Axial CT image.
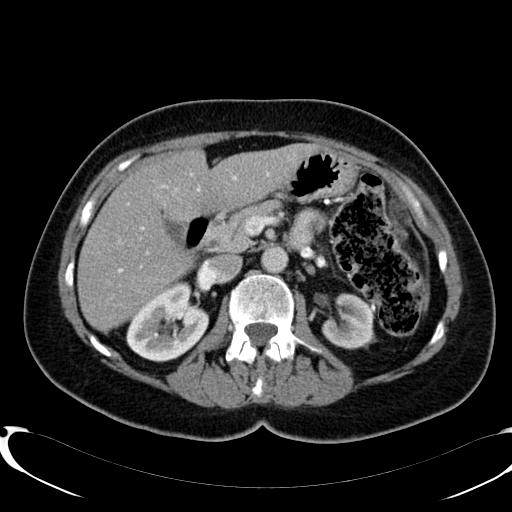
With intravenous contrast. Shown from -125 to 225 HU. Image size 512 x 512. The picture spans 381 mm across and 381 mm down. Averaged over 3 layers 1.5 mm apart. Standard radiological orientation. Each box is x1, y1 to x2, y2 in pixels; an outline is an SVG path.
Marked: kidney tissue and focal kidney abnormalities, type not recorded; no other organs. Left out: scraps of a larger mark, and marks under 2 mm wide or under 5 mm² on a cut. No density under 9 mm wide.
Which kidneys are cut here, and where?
The right renal parenchyma is at x1=126 y1=282 x2=210 y2=364. The left renal parenchyma is at x1=321 y1=291 x2=376 y2=350; the slice crosses its middle third.
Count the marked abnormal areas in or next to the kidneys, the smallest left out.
None.
No focal abnormality is recorded in either kidney on this cut.